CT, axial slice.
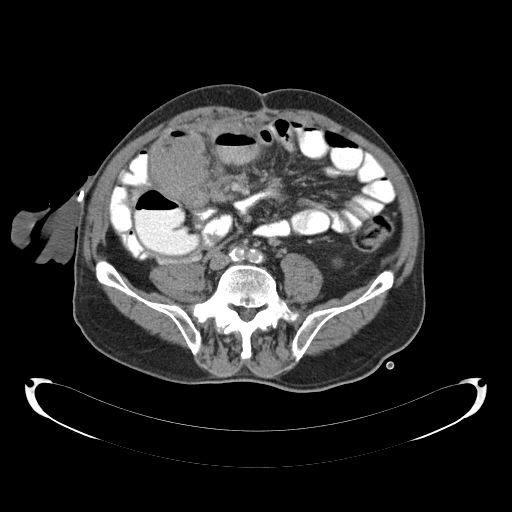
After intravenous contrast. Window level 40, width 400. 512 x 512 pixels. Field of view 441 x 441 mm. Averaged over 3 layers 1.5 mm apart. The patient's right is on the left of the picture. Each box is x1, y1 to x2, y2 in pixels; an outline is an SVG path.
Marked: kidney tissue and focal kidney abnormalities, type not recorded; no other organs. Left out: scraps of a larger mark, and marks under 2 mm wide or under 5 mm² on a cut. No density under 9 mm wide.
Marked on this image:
No right kidney on this image. No left kidney tissue is outlined on this cut, only the focal abnormality.
- Focal abnormality of the left kidney, at x1=331 y1=256 x2=344 y2=270; seen only at its margin on this cut.